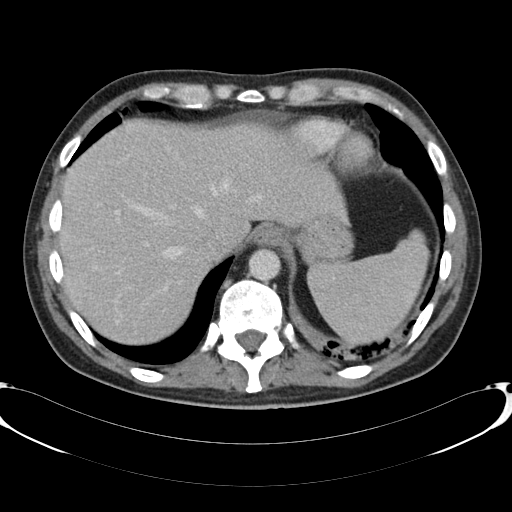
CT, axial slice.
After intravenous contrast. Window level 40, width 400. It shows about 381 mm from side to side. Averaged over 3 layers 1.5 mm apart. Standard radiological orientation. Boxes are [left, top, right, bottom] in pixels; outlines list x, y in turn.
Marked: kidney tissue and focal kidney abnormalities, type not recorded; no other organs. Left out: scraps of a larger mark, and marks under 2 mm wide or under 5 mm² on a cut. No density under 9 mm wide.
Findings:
No kidney is on this slice, which lies about 3 cm above the level of the kidneys.